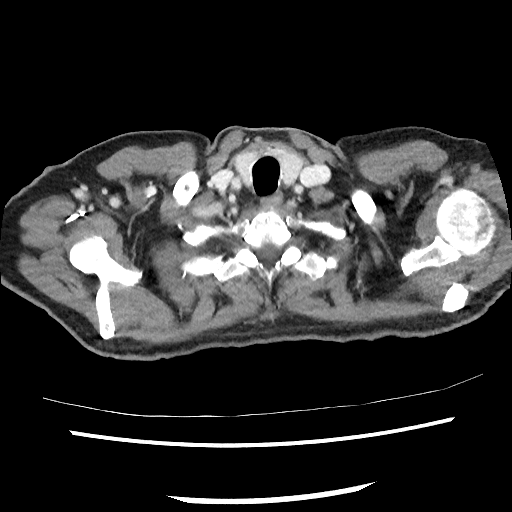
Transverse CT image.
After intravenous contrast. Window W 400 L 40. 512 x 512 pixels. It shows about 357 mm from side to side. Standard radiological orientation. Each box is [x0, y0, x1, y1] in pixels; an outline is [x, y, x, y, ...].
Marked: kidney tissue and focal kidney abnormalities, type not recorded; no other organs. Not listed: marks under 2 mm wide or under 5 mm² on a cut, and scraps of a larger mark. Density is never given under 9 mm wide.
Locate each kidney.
No kidney is on this slice, which lies about 25 cm above the level of the kidneys.
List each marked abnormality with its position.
None.